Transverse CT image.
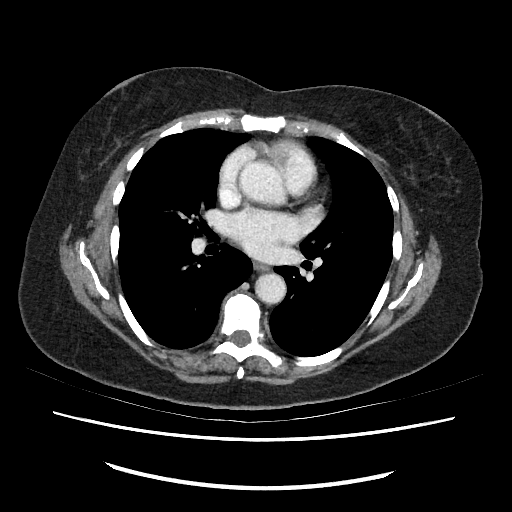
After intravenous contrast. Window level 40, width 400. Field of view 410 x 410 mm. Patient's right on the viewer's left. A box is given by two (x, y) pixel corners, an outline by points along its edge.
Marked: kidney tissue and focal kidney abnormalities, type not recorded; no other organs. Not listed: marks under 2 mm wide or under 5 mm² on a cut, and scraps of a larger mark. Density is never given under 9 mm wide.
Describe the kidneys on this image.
The slice lies above the level of the kidneys, by roughly 12 cm; no kidney tissue is cut.